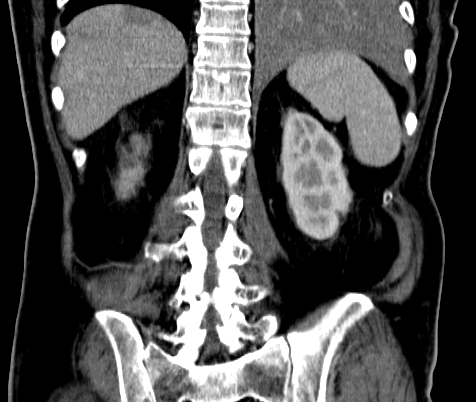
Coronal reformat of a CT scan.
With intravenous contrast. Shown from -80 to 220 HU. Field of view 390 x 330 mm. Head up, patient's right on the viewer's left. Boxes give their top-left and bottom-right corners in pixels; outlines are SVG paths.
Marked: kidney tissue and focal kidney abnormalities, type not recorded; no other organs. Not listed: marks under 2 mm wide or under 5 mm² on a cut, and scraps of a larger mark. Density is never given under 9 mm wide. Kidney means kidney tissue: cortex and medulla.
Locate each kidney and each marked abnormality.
Right kidney x1=117 y1=136 x2=154 y2=200. Left kidney tissue: x1=279 y1=108 x2=355 y2=242.
- 17 x 9 mm lesion of the right kidney, upper pole, at x1=118 y1=109 x2=132 y2=132; separate from the kidney tissue on this cut, joined to it elsewhere.
- 11 x 9 mm lesion of the right kidney, upper pole, at x1=127 y1=133 x2=142 y2=145.
- Lesion of the left kidney, lateral lower pole, 6 x 4 mm, at x1=335 y1=209 x2=343 y2=217.
- Left renal lesion, at x1=347 y1=202 x2=354 y2=208; under 5 mm on this cut.